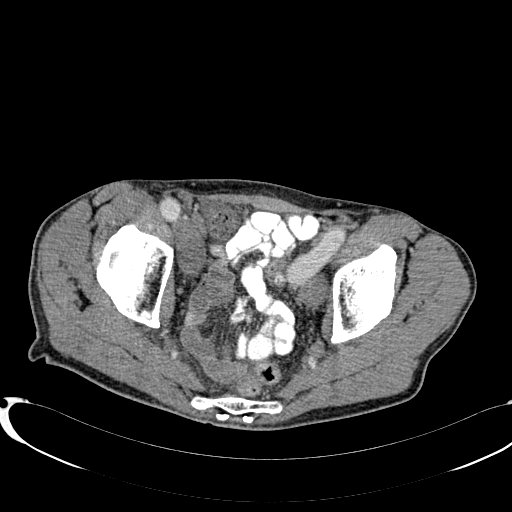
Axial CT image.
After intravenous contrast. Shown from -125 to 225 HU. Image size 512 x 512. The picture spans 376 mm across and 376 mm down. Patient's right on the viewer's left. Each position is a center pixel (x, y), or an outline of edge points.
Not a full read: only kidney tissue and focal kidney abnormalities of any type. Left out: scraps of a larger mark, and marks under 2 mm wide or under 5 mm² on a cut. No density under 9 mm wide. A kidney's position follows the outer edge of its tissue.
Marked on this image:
The slice lies below the level of the kidneys, by roughly 16 cm; no kidney tissue is cut.